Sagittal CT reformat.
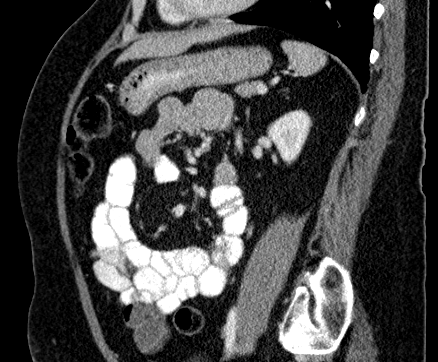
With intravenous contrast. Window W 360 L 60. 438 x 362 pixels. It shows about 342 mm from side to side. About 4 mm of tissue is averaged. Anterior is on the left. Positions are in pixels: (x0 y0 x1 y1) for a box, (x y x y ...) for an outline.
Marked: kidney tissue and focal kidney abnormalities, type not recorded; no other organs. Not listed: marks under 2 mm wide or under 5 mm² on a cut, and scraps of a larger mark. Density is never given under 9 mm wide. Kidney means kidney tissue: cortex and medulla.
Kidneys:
Left kidney (266 108 313 166).